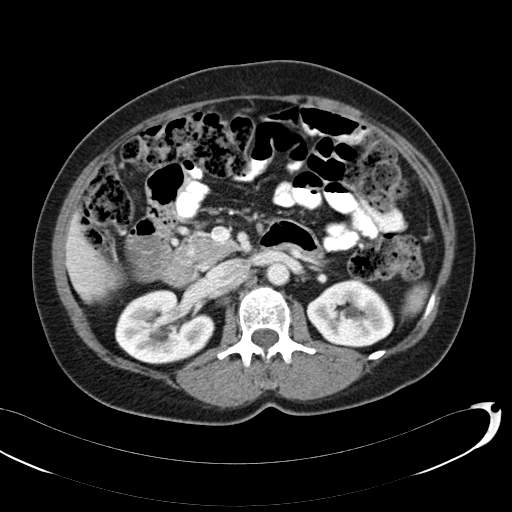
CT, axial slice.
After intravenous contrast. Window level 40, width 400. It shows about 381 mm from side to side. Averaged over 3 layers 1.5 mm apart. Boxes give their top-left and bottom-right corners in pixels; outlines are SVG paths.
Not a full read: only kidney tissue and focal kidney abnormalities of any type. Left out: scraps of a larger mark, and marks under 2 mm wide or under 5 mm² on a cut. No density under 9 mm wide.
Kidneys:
The right renal parenchyma is at x1=114 y1=289 x2=216 y2=365, at the level of its middle third. Left kidney x1=305 y1=279 x2=394 y2=349.
No focal abnormality is marked in either kidney on this image.